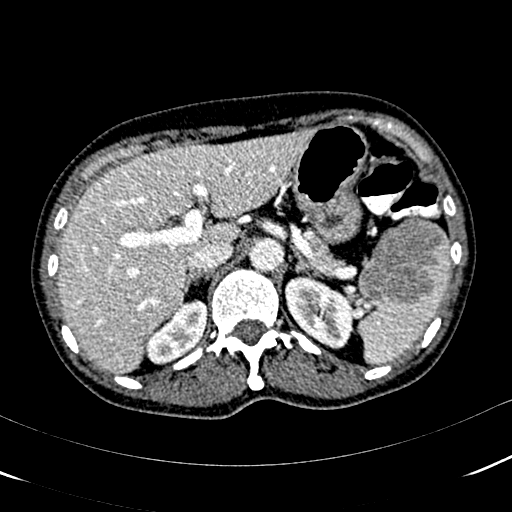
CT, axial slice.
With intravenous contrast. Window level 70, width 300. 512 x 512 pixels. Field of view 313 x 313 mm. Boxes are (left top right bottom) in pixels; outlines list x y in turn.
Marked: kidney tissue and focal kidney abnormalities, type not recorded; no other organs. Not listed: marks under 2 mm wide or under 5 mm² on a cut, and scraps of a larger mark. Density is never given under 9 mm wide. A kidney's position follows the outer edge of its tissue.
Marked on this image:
Right kidney tissue: outline (190 302 199 302 202 304 204 303 205 306 207 306 206 328 199 342 189 352 178 359 172 360 172 362 166 364 151 363 147 357 148 341 156 332 163 328 181 308), cut through its upper pole. Left kidney tissue: outline (298 278 309 278 310 280 324 283 331 291 339 293 341 296 344 296 346 299 348 299 350 307 352 308 352 330 348 335 347 342 342 346 342 348 333 348 329 347 328 345 321 344 318 340 314 339 308 332 306 332 302 327 299 326 299 323 294 319 293 313 290 311 287 305 286 286 290 281 297 280), at the level of its upper pole.
No abnormality is recorded in the right kidney on this cut.